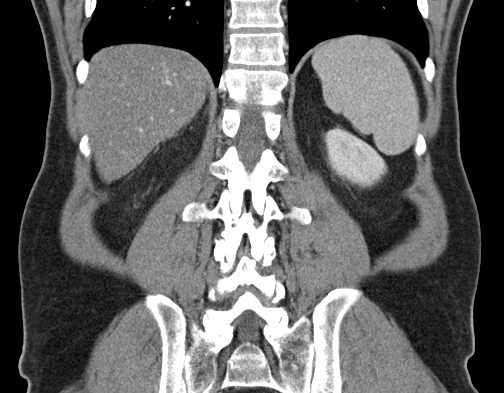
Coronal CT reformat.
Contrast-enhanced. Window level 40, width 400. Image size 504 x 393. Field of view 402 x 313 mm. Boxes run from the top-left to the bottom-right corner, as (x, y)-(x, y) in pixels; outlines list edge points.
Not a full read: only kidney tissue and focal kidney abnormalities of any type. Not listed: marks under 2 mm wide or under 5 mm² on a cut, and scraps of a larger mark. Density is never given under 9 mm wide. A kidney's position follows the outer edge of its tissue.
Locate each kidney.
No right kidney on this image. Left kidney (324, 125)-(387, 187).
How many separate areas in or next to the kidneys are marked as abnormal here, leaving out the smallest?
None.
The left kidney shows no marked lesion here.